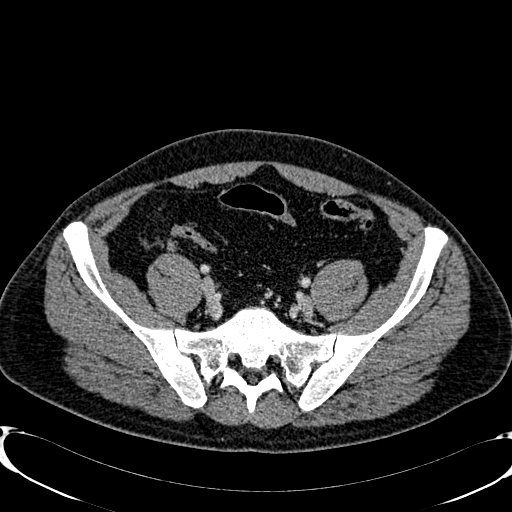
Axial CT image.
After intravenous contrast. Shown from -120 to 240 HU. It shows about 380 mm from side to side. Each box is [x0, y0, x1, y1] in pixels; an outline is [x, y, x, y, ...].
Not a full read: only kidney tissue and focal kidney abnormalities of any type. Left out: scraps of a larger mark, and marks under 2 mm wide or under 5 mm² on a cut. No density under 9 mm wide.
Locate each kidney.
This slice is about 13 cm below the level of the kidneys and shows no kidney.
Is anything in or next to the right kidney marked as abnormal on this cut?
No.
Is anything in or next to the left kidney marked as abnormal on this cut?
No.